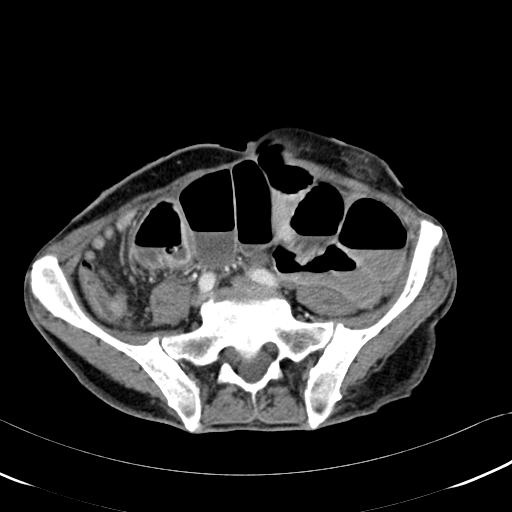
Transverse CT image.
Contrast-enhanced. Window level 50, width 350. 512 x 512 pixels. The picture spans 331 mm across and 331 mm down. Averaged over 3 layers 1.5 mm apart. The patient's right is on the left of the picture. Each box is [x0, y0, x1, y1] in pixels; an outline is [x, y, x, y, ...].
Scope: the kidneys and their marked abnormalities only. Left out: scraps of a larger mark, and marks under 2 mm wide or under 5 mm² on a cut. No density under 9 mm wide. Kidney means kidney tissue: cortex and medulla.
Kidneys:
The slice lies below the level of the kidneys, by about 9 cm; no kidney tissue is cut.